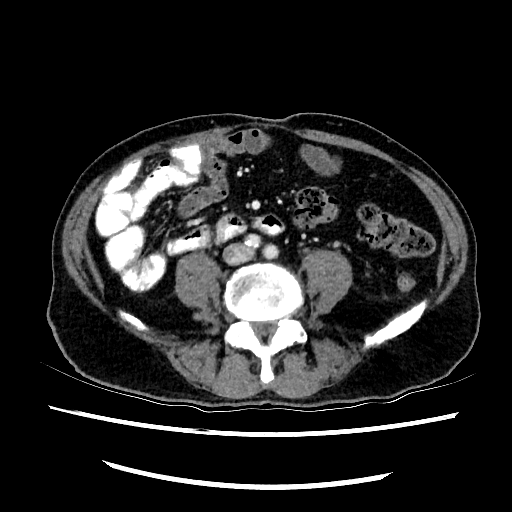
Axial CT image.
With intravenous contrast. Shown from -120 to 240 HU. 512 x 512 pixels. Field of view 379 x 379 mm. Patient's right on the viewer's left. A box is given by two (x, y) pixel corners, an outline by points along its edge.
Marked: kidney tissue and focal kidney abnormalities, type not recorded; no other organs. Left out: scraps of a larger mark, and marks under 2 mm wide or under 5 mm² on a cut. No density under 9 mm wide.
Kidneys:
This slice is about 4 cm below the level of the kidneys and shows no kidney.